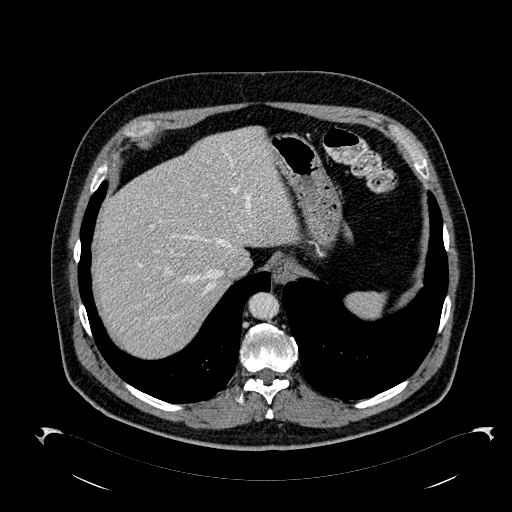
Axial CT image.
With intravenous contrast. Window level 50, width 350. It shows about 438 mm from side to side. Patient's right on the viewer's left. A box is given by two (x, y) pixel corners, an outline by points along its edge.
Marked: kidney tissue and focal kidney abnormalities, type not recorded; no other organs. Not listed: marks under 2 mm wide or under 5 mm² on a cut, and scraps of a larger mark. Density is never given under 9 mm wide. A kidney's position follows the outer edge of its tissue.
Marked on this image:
No kidney is on this slice, which lies roughly 5 cm above the level of the kidneys.